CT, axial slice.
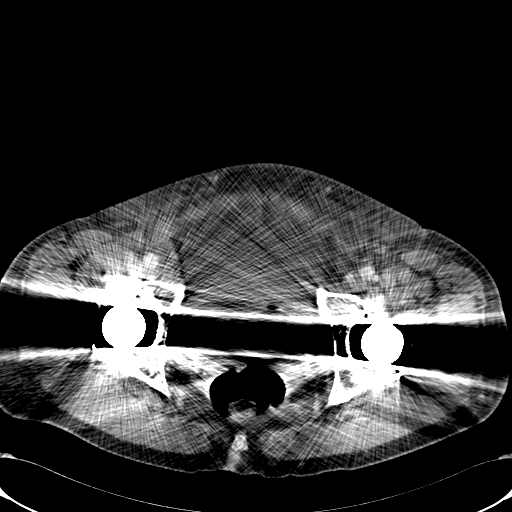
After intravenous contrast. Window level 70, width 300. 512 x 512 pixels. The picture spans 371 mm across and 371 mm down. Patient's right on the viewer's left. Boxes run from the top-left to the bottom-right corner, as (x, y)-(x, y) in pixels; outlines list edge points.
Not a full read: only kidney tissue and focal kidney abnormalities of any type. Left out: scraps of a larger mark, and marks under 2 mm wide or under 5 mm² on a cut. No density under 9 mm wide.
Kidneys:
No kidney is on this slice, which lies about 15 cm below the level of the kidneys.